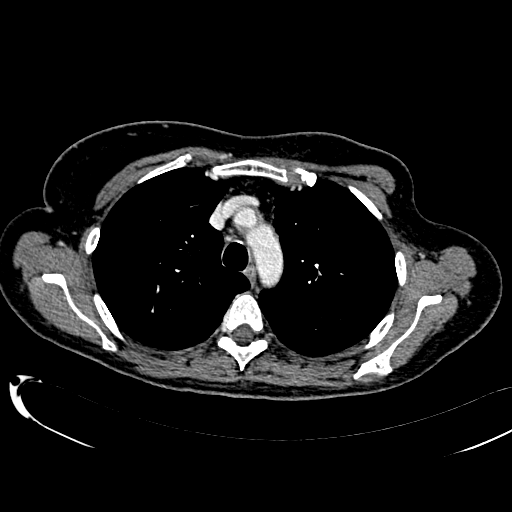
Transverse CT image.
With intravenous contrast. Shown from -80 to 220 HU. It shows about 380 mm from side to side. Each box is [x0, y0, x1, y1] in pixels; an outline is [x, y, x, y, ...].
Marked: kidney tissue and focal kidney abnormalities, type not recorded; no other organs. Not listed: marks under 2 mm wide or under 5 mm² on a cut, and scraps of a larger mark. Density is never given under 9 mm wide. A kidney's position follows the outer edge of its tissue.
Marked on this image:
This slice is about 19 cm above the level of the kidneys and shows no kidney.